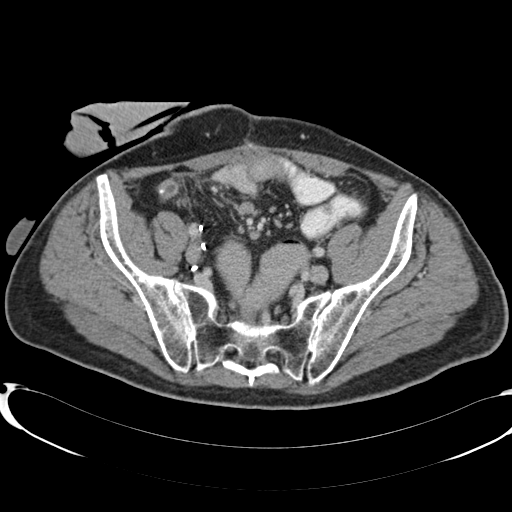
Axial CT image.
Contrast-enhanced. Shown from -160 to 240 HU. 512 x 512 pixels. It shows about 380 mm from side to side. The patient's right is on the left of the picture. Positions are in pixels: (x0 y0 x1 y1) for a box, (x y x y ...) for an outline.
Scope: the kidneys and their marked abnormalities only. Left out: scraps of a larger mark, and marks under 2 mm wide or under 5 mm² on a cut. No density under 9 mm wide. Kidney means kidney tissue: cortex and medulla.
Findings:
This slice is roughly 7 cm below the level of the kidney and shows no kidney.